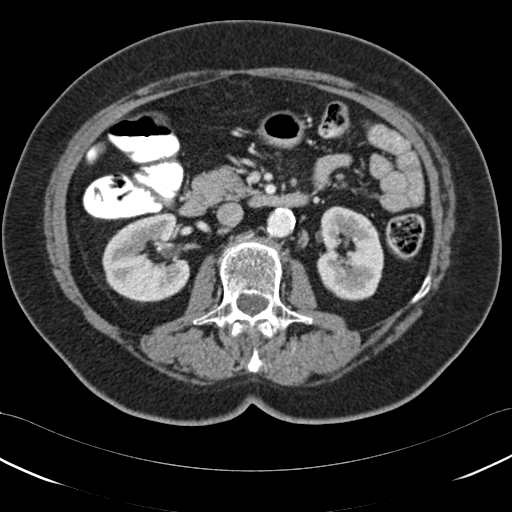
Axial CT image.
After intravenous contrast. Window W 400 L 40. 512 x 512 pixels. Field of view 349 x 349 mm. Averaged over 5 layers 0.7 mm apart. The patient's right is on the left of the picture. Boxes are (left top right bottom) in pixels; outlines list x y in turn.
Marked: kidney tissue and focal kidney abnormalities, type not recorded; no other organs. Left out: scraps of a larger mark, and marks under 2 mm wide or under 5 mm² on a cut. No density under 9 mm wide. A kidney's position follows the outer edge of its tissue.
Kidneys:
Right kidney tissue: (101 212 191 303), at the level of its mid portion. The left renal parenchyma is at (315 204 385 303).
| Finding and side | Description | Size on this cut | Attenuation | Position |
|---|---|---|---|---|
| abnormality, left kidney | smaller than 5 mm in this plane | - | - | (326 258 334 265) |
No abnormality is recorded in the right kidney on this cut.